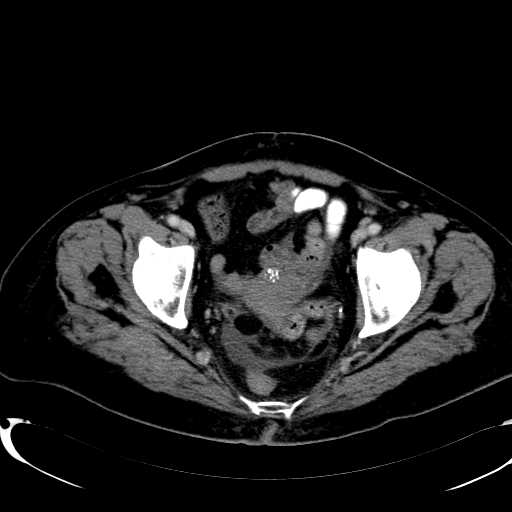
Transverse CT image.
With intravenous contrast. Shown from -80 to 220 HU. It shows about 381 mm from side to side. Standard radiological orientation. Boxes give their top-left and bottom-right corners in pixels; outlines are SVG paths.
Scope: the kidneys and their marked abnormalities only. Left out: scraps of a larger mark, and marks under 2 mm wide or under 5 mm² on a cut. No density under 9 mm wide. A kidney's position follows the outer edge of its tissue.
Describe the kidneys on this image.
This slice is about 13 cm below the level of the kidneys and shows no kidney.